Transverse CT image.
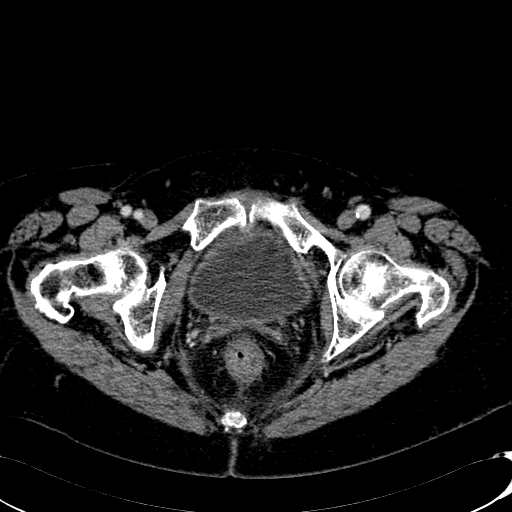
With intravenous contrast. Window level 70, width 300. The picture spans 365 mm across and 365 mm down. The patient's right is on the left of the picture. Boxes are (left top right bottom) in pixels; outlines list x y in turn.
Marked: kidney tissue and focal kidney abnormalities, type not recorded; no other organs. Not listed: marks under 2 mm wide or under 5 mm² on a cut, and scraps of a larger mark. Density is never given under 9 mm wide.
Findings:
The slice lies below the level of the kidneys, by about 15 cm; no kidney tissue is cut.